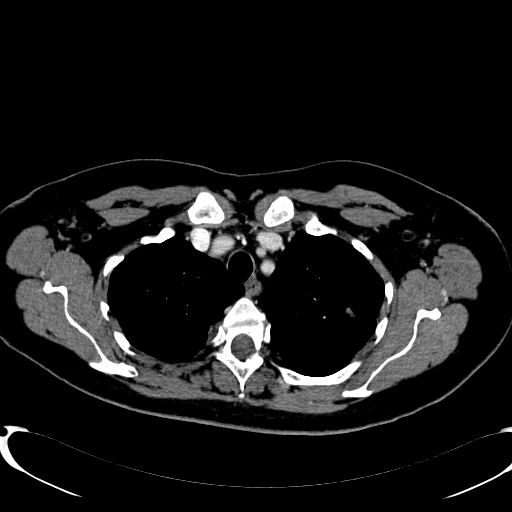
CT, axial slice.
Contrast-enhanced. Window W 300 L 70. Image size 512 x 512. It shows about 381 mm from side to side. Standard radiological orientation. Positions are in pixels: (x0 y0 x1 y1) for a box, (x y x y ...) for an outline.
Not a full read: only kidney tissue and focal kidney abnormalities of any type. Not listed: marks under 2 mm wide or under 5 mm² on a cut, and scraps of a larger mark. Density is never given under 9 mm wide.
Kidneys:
The slice lies above the level of the kidneys, by roughly 21 cm; no kidney tissue is cut.